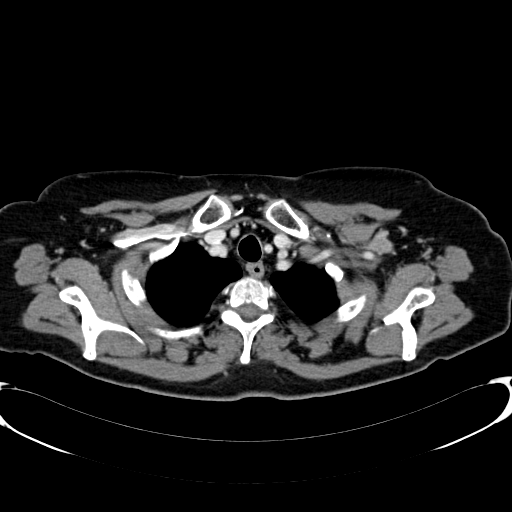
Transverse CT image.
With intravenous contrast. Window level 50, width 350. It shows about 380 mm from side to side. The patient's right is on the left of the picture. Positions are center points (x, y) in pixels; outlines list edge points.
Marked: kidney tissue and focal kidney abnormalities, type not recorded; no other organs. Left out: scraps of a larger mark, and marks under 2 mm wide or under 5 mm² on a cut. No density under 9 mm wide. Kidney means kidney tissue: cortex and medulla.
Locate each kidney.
This slice is about 25 cm above the level of the kidney and shows no kidney.
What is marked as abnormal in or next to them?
None.